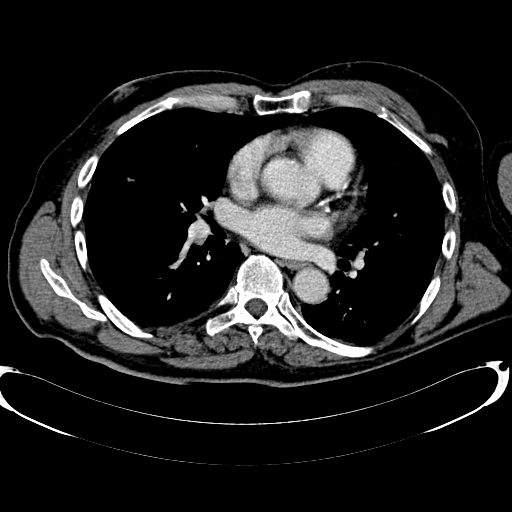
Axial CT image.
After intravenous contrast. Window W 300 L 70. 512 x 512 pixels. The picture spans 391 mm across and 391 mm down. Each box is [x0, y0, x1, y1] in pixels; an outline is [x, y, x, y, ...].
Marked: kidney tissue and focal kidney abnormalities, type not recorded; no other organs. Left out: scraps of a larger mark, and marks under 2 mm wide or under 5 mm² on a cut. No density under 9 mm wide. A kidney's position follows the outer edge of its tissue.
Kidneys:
This slice is roughly 14 cm above the level of the kidneys and shows no kidney.